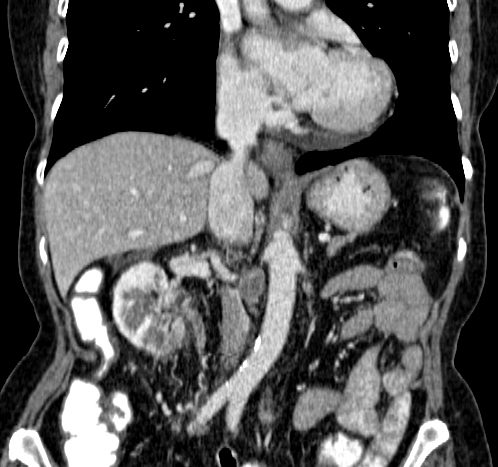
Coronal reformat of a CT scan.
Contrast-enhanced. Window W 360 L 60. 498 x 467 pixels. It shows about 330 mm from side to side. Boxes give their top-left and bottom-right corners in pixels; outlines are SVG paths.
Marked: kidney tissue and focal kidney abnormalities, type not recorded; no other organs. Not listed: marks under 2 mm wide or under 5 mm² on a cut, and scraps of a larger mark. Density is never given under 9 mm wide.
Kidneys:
Right kidney tissue: outline M139 263H155L161 267L164 273L170 277V285L173 288H176L178 291L177 300L163 312V320L165 322H173L177 319L184 320V333L181 342L177 347L169 352L170 355L168 356H152L145 351H142L117 330L114 317L113 292L118 281L125 272Z. The left kidney is not seen on this cut.
No abnormality is recorded in the right kidney on this cut.